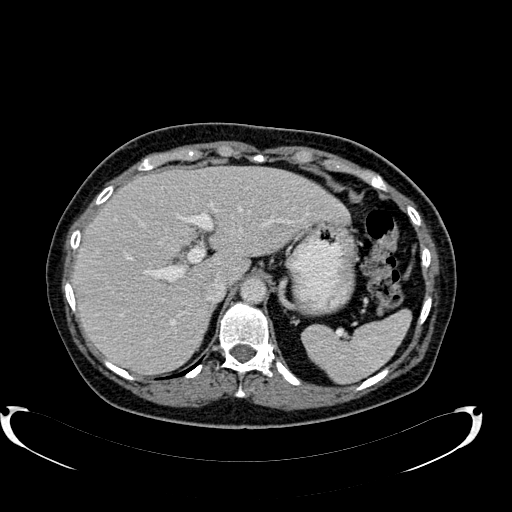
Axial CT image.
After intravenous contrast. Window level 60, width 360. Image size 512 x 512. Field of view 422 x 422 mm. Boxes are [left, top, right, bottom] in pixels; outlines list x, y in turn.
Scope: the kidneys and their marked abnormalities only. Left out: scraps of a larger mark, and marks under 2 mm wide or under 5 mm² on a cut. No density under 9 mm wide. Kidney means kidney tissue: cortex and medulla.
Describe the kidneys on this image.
This slice is less than 3 cm above the level of the kidneys and shows no kidney.